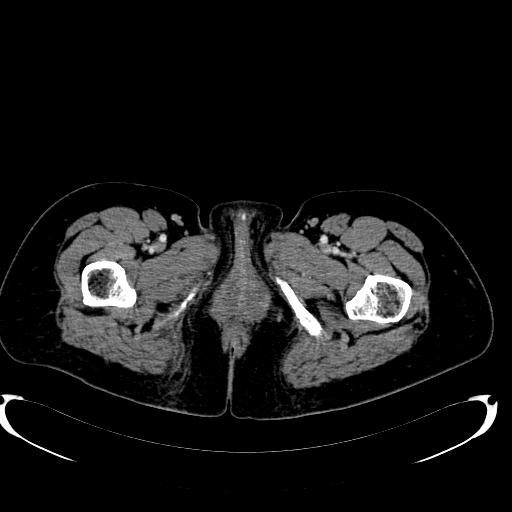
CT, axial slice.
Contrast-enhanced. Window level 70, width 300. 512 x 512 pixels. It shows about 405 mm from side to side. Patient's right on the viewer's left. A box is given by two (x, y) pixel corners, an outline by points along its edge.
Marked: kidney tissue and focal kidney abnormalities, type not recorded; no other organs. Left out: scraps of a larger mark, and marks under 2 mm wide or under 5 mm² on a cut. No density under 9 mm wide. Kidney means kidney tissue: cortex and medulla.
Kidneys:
This slice is roughly 24 cm below the level of the kidney and shows no kidney.